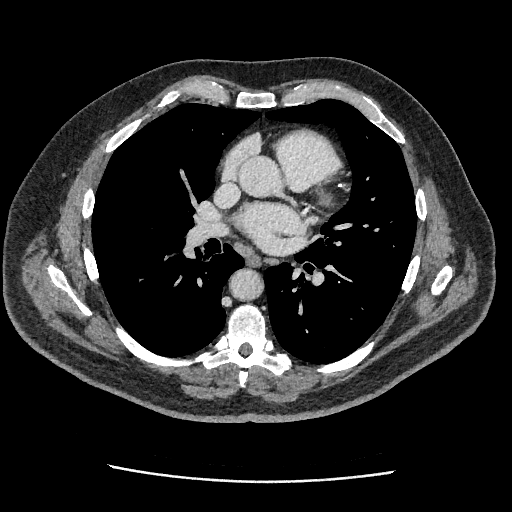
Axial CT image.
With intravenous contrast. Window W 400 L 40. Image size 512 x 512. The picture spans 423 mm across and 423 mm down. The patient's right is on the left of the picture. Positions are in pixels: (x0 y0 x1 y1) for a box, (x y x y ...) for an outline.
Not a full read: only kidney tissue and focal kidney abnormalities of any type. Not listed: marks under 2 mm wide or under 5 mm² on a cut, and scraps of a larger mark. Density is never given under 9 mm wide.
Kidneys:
No kidney is on this slice, which lies roughly 13 cm above the level of the kidneys.